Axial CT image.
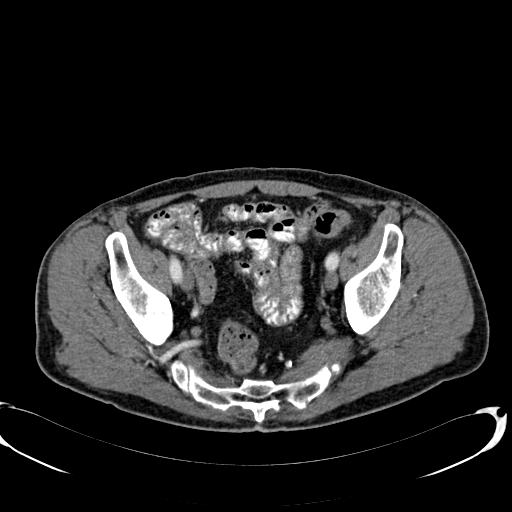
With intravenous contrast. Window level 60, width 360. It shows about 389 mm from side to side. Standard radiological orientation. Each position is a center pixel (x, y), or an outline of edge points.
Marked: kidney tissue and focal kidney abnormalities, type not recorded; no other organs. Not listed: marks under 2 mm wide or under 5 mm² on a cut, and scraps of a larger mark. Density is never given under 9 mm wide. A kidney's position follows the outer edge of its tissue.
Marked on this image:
The slice lies below the level of the kidney, by about 12 cm; no kidney tissue is cut.